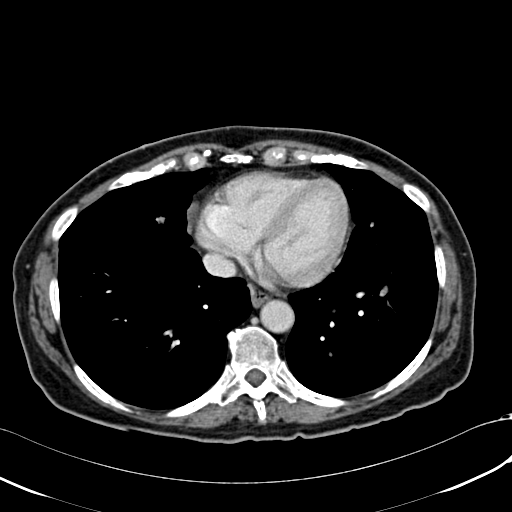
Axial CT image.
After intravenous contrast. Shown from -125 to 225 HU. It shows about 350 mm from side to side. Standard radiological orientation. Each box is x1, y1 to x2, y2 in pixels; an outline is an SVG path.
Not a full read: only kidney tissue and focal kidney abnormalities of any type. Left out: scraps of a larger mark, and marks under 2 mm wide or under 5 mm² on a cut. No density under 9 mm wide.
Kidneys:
The slice lies above the level of the kidneys, by roughly 8 cm; no kidney tissue is cut.